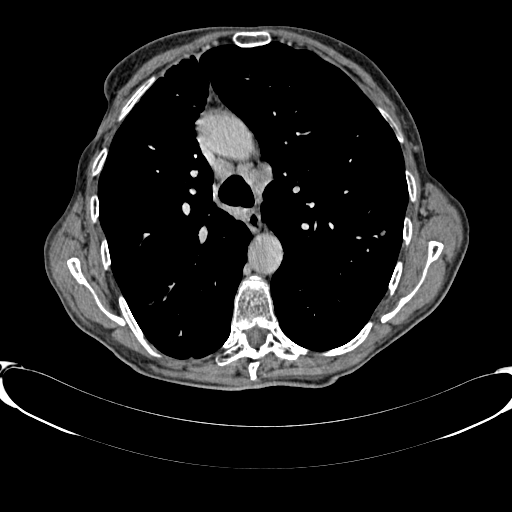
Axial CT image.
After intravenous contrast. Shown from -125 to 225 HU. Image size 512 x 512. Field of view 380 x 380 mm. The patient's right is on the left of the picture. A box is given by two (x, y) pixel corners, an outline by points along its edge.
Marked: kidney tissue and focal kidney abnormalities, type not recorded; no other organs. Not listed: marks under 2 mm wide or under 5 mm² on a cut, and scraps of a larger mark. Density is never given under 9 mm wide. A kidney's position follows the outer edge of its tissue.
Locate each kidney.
The slice lies above the level of the kidneys, by roughly 13 cm; no kidney tissue is cut.
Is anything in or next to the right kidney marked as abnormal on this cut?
No.
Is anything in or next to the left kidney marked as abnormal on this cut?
No.